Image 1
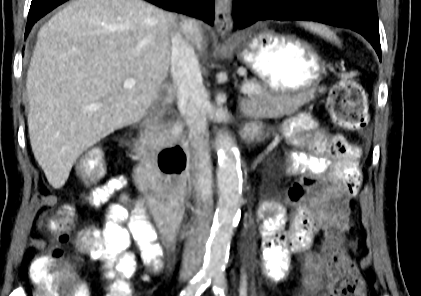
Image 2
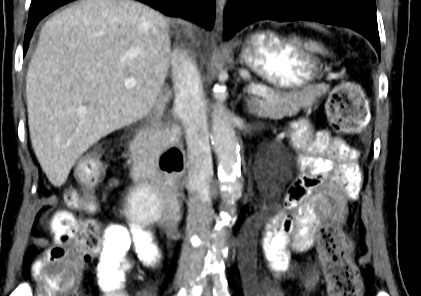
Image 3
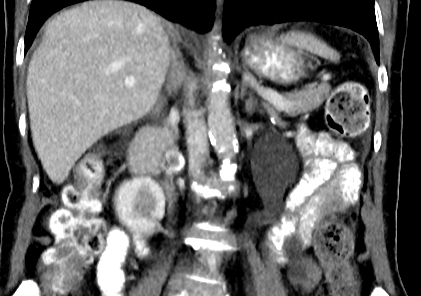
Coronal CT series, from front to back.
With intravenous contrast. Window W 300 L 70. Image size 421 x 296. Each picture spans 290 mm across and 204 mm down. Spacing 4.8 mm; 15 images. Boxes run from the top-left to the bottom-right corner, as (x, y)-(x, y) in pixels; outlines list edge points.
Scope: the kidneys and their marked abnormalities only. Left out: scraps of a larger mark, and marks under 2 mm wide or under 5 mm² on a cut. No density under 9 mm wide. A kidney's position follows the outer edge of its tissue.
The right kidney comes into view on image 2. Image 3: right kidney (114, 175)-(167, 238). Images 1 to 3: no lesion recorded.
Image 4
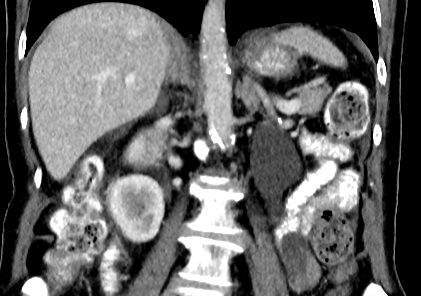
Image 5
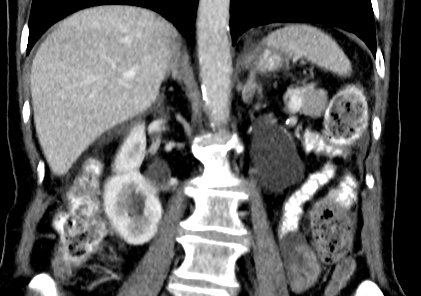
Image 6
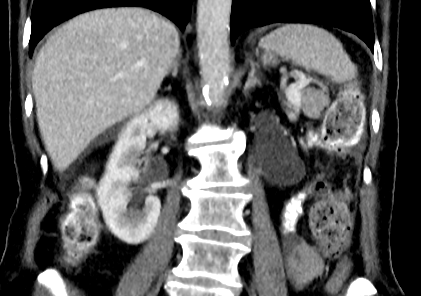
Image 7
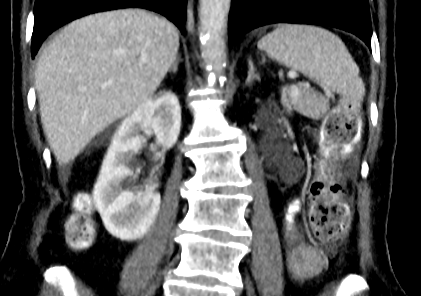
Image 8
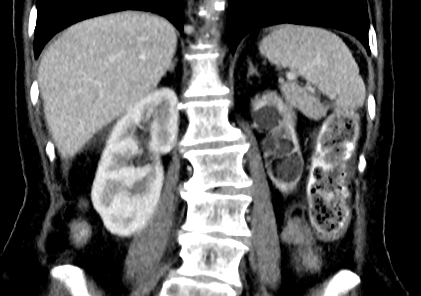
The left kidney comes into view on image 8. Images 4 to 8: no lesion recorded.
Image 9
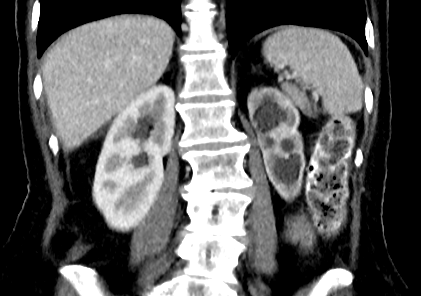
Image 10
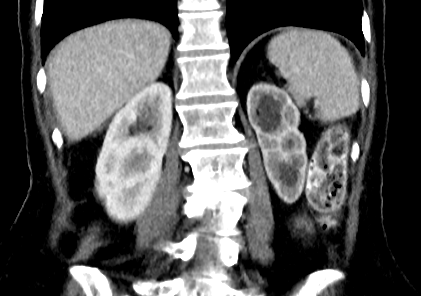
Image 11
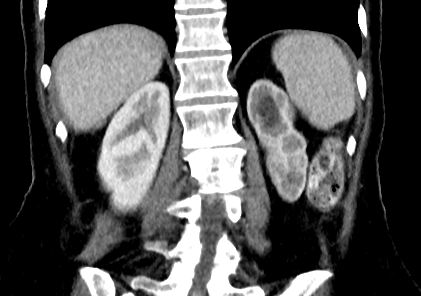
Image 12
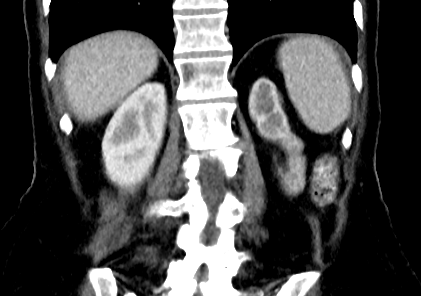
Image 12: right kidney (101, 80)-(169, 191) and left kidney (247, 75)-(306, 195). No lesion is marked on images 9 to 12.
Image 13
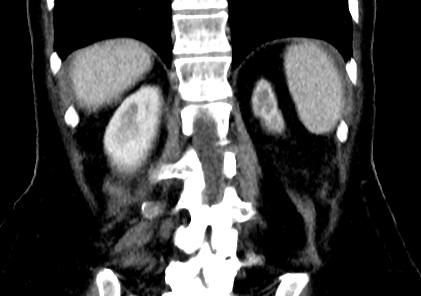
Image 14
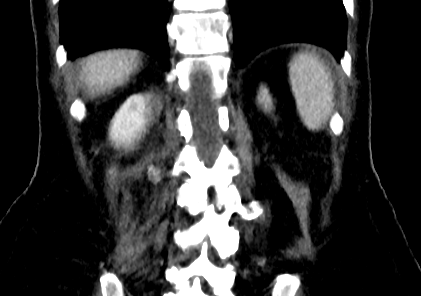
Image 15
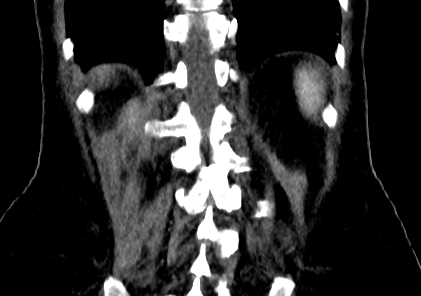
Image 13: right kidney (102, 85)-(163, 172) and left kidney (250, 78)-(285, 132). Images 13 to 15: no lesion recorded. Left kidney: last seen on image 14. Right kidney: last seen on image 14.
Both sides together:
Right kidney: about 12 cm long, about 130 mL of kidney tissue, no marked lesions.
The left kidney measures about 9 cm from pole to pole (tissue volume about 30 mL), with no marked lesions.